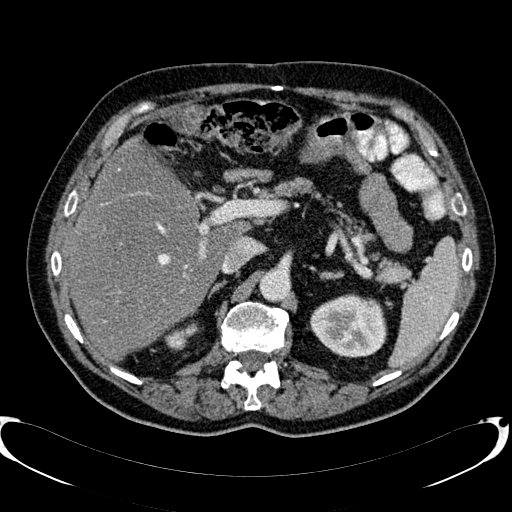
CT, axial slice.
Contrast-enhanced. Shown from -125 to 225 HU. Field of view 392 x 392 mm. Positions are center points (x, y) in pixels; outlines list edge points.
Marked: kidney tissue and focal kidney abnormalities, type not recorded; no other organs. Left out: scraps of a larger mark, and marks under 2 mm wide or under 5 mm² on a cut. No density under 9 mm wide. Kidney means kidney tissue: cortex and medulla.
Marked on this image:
Right kidney tissue: outline (196, 321) (197, 323) (199, 323) (199, 330) (192, 337) (190, 337) (188, 339) (188, 342) (183, 349) (171, 349) (170, 347) (168, 347) (166, 345) (165, 337) (168, 333) (171, 333) (174, 330) (182, 329) (186, 327) (188, 324) (194, 323); the slice crosses its upper pole. Left kidney tissue: outline (344, 295) (358, 295) (361, 298) (372, 298) (377, 300) (383, 307) (385, 322) (387, 323) (387, 336) (385, 337) (384, 344) (374, 354) (365, 355) (364, 357) (346, 357) (345, 355) (334, 353) (332, 350) (325, 346) (313, 332) (311, 325) (312, 313) (321, 304), cut through its upper pole.
No lesion is recorded in either kidney on this cut.